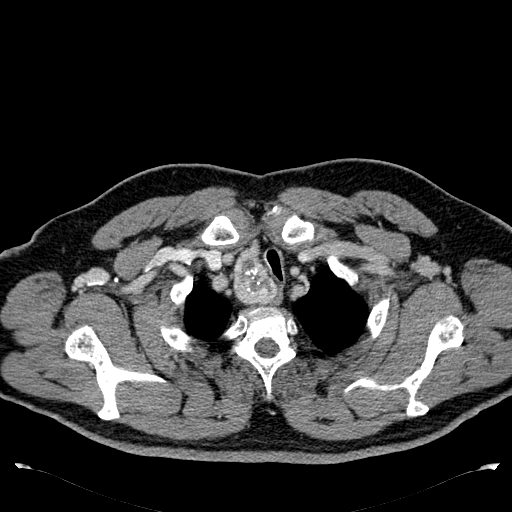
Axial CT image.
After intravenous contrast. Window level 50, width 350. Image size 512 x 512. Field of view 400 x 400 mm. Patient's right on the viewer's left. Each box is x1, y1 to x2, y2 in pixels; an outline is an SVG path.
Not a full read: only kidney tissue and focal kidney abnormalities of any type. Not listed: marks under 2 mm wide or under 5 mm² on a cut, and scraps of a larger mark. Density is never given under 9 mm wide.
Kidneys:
This slice is roughly 26 cm above the level of the kidneys and shows no kidney.